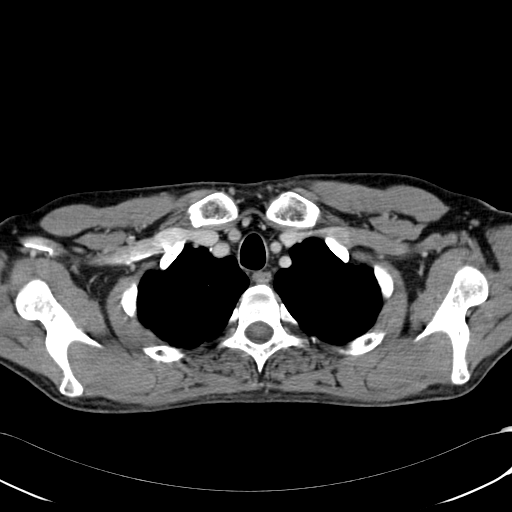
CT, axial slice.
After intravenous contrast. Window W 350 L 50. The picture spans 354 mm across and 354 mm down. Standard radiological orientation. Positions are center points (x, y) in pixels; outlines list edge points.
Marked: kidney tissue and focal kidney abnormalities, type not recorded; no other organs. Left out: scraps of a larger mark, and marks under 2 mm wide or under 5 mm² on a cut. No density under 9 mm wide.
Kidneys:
The slice lies above the level of the kidneys, by about 27 cm; no kidney tissue is cut.